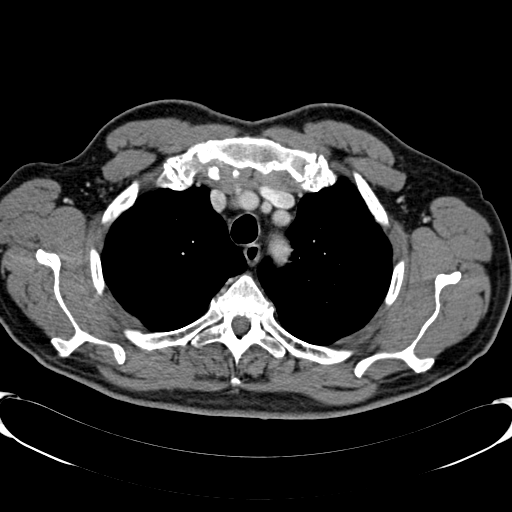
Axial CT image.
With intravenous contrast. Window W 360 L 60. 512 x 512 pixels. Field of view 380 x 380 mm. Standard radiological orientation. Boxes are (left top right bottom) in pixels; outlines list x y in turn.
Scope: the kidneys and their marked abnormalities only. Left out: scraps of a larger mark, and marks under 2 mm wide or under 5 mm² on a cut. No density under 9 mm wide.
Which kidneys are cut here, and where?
The slice lies above the level of the kidneys, by roughly 23 cm; no kidney tissue is cut.
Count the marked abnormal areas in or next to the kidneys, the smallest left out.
None.